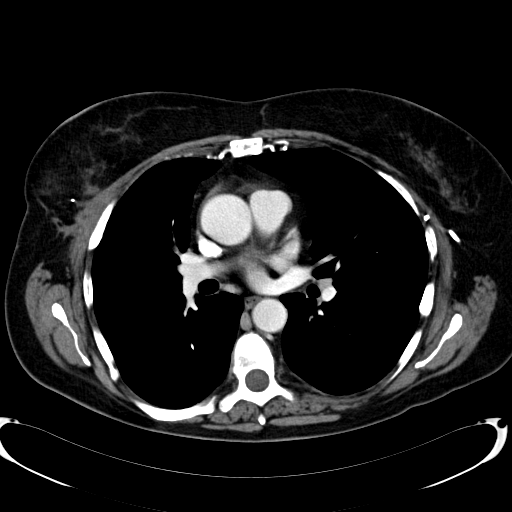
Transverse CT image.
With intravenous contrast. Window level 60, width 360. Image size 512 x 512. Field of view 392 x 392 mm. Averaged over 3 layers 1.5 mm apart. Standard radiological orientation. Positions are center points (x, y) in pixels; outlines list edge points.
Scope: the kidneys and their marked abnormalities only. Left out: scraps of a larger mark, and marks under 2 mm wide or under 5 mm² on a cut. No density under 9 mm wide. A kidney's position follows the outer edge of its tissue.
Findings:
The slice lies above the level of the kidneys, by about 16 cm; no kidney tissue is cut.